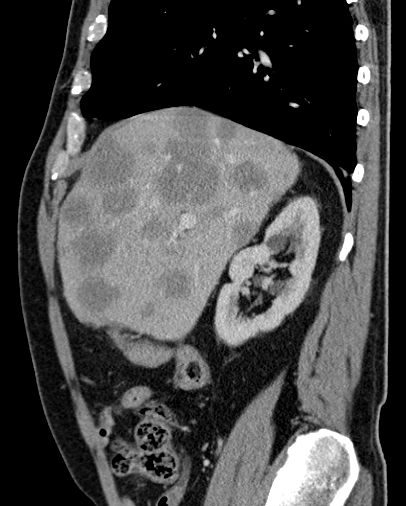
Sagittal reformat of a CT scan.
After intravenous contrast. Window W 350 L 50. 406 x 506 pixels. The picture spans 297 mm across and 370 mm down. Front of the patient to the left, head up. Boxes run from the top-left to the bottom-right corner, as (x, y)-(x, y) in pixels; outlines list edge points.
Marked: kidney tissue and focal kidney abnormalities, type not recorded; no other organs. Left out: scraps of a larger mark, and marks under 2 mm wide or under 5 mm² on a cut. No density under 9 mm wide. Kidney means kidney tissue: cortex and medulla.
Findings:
Right kidney tissue: (213, 194)-(322, 348).
- 18 x 14 mm lesion of the right kidney, at (264, 233)-(289, 255); attenuation near 15 HU, close to water in density.